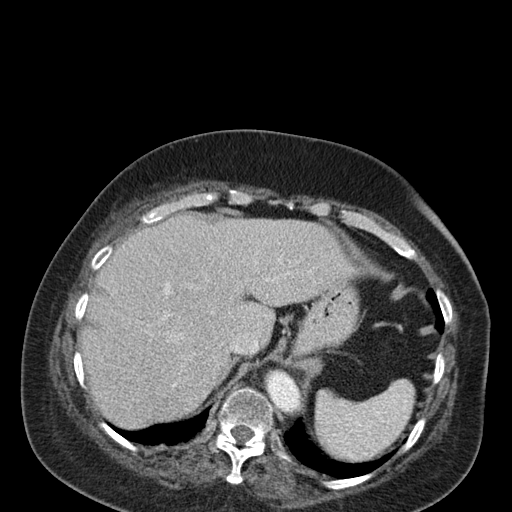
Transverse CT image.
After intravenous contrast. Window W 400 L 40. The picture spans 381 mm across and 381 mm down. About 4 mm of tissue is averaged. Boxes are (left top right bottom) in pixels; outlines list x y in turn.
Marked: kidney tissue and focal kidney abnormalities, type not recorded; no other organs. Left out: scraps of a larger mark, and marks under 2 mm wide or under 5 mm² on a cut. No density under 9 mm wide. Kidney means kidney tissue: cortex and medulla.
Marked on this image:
No kidney is on this slice, which lies less than 3 cm above the level of the kidneys.